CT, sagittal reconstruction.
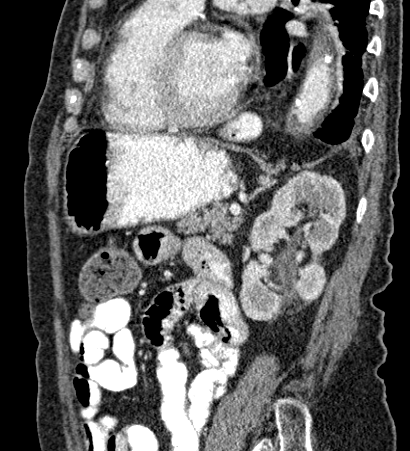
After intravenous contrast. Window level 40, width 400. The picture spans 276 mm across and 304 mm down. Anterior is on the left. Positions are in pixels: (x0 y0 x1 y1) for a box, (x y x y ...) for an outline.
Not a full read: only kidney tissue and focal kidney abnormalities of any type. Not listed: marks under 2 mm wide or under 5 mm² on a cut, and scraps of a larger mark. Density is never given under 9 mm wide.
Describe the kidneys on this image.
Left kidney tissue: in two parts, outline (251 260 260 262 263 266 263 281 271 290 273 296 280 302 273 317 269 319 256 320 249 318 245 313 241 303 240 291 243 285 243 272 248 262) and outline (305 171 313 171 324 176 330 176 337 180 340 183 345 195 345 218 340 225 337 239 330 250 327 251 321 257 320 260 325 273 324 289 311 302 304 301 299 296 296 290 297 280 300 277 301 271 313 259 313 253 307 239 310 231 310 224 317 217 319 211 317 209 314 209 309 201 304 199 300 202 297 208 299 213 294 216 296 222 283 224 276 233 276 240 267 250 253 251 249 245 249 234 251 232 252 225 261 213 270 208 276 192 284 186 289 180 295 178).
No lesion is recorded in the left kidney on this cut.